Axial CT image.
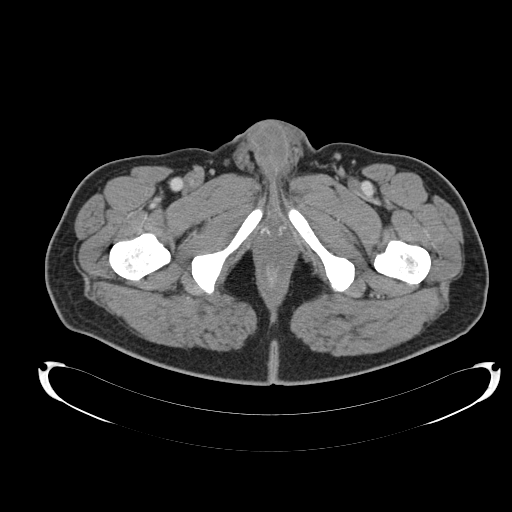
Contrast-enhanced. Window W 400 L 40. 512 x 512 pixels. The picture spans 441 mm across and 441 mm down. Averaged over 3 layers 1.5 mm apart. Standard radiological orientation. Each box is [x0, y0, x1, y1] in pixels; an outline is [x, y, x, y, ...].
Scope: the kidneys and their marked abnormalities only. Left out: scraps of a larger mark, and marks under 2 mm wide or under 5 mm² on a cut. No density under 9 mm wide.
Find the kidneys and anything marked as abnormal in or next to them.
The slice lies below the level of the kidneys, by about 21 cm; no kidney tissue is cut.